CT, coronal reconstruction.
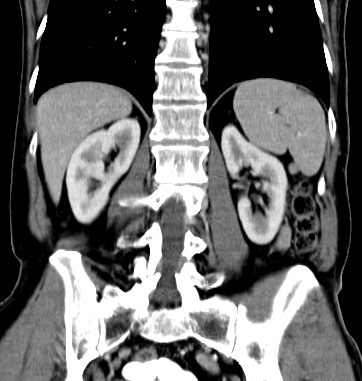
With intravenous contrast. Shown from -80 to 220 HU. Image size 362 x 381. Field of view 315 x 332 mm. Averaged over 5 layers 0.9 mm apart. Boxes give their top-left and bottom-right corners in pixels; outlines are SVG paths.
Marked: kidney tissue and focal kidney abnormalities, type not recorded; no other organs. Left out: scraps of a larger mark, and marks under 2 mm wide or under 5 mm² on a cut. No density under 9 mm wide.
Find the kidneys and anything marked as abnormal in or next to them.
Right kidney x1=64 y1=116 x2=143 y2=226. The left renal parenchyma is at x1=219 y1=122 x2=290 y2=247.
No lesion is recorded in either kidney on this cut.